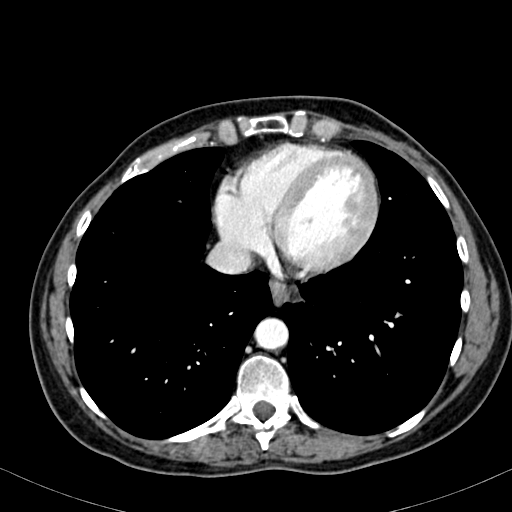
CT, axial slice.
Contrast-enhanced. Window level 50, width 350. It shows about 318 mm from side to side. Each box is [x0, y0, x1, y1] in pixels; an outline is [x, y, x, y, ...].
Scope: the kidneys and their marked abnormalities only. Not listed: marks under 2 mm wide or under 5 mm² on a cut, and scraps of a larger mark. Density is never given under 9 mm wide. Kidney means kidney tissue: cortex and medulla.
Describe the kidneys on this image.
The slice lies above the level of the kidneys, by about 7 cm; no kidney tissue is cut.